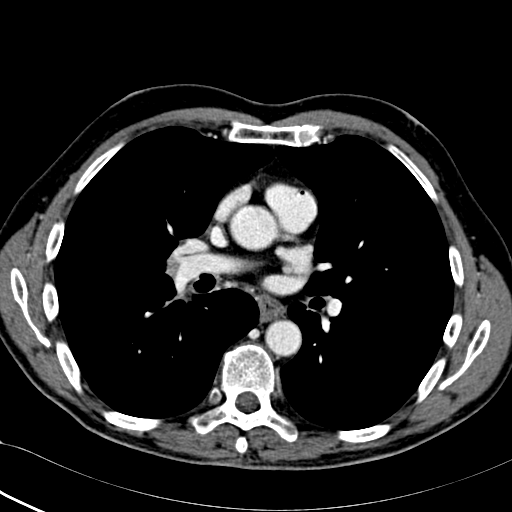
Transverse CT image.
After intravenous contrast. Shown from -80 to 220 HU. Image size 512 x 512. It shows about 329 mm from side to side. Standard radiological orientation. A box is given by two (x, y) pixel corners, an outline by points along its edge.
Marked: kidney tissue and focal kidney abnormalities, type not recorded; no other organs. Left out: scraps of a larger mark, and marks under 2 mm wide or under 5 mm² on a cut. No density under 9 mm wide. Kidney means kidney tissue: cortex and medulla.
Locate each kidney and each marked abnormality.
No kidney is on this slice, which lies roughly 13 cm above the level of the kidney.